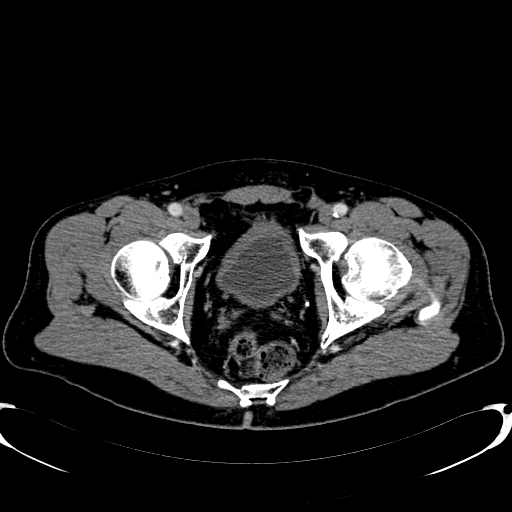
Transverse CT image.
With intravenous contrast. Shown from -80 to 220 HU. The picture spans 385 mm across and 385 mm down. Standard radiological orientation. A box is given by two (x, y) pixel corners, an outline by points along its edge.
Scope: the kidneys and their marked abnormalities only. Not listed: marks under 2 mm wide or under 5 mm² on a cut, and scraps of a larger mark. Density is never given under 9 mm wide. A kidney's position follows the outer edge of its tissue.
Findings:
This slice is about 15 cm below the level of the kidneys and shows no kidney.